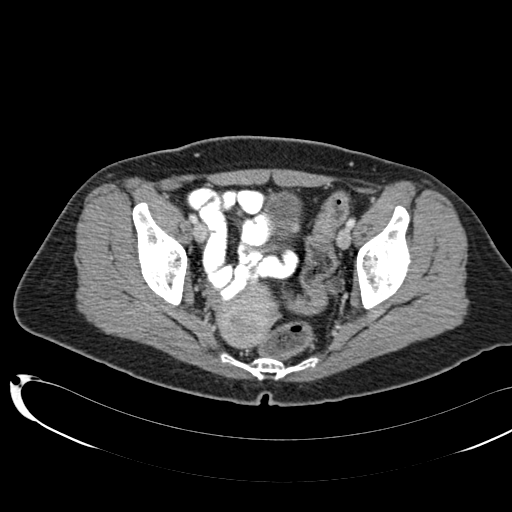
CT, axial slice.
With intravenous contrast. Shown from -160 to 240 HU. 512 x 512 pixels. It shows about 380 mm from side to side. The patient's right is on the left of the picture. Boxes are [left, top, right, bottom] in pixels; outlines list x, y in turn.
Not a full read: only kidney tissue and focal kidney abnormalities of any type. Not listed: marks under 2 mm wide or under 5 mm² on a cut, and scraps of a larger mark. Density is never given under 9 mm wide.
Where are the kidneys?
The slice lies below the level of the kidneys, by about 13 cm; no kidney tissue is cut.
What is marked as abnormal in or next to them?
None.